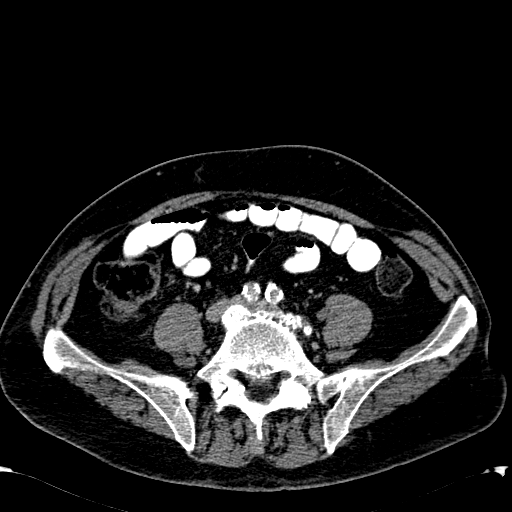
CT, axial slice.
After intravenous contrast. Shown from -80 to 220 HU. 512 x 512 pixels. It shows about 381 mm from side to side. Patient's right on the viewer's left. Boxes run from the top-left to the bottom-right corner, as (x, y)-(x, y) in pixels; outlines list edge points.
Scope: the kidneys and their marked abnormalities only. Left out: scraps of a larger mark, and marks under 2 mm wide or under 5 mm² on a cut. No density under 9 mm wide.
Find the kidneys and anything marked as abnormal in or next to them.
The slice lies below the level of the kidneys, by about 6 cm; no kidney tissue is cut.